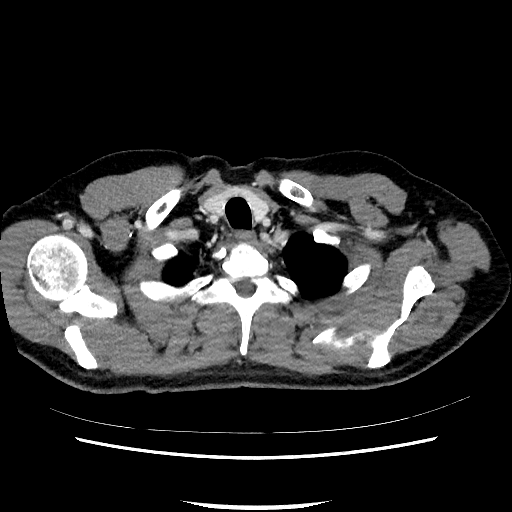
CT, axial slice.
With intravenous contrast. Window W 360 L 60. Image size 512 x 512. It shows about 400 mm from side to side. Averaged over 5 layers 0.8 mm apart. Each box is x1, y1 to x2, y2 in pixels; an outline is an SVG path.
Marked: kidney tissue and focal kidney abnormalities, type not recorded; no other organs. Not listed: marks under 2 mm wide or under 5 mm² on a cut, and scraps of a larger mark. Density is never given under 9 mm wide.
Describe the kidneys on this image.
The slice lies above the level of the kidneys, by about 26 cm; no kidney tissue is cut.